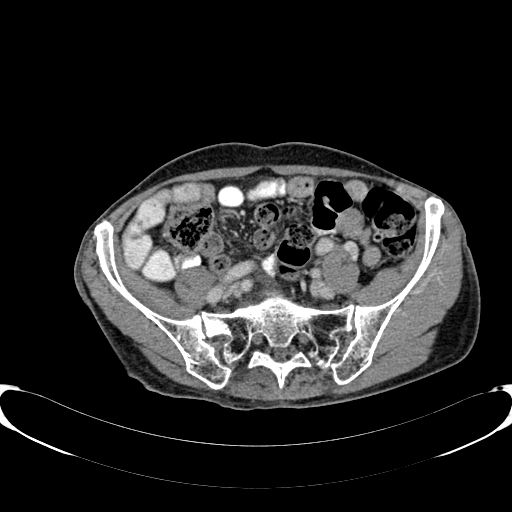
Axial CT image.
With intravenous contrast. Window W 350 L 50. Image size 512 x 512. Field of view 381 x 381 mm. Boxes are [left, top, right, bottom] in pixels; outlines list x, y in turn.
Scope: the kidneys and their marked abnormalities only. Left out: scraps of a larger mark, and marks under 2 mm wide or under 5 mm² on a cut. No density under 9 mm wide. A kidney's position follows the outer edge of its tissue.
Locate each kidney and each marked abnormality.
The slice lies below the level of the kidneys, by roughly 4 cm; no kidney tissue is cut.